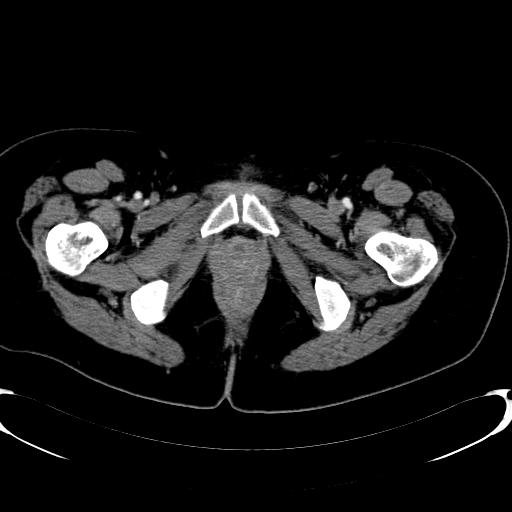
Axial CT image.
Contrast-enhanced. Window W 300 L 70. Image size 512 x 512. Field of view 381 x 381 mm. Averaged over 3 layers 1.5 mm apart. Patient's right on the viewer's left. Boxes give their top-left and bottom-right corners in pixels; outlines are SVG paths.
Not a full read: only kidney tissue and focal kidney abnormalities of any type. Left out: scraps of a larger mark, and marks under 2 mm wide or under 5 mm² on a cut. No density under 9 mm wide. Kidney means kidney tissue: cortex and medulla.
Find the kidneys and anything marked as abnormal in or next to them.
No kidney is on this slice, which lies about 20 cm below the level of the kidneys.